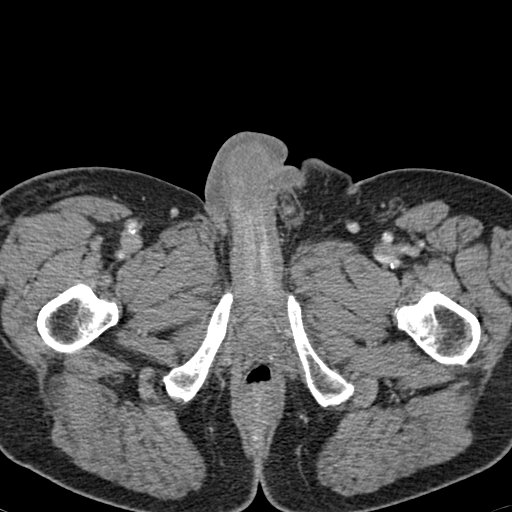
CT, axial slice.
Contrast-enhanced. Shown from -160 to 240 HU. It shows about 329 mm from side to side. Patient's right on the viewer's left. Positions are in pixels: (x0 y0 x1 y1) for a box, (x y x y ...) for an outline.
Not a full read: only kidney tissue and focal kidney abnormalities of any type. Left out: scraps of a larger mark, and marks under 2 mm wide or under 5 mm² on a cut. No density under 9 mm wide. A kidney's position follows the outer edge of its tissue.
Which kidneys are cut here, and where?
The slice lies below the level of the kidneys, by about 21 cm; no kidney tissue is cut.
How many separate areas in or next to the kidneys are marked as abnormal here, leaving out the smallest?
None.